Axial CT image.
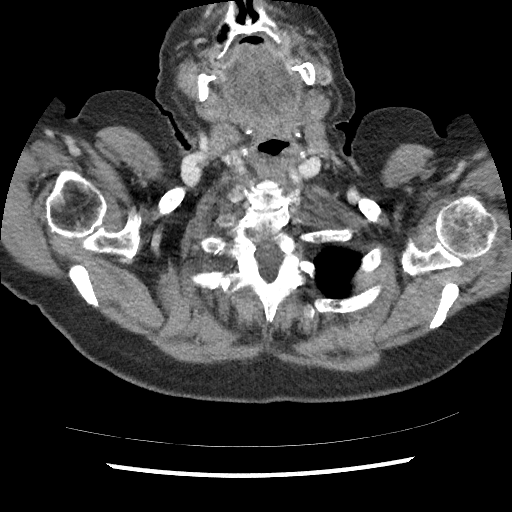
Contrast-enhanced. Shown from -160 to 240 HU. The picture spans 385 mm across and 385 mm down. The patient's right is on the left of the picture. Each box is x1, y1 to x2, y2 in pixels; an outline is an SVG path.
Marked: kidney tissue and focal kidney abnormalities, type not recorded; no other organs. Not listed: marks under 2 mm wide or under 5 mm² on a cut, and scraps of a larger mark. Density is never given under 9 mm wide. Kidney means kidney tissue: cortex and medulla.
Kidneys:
The slice lies above the level of the kidneys, by about 21 cm; no kidney tissue is cut.